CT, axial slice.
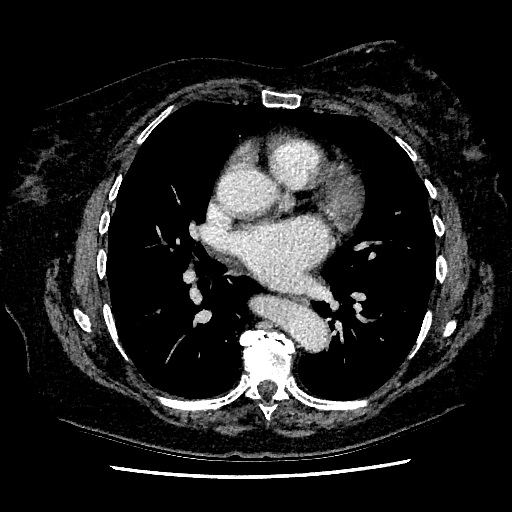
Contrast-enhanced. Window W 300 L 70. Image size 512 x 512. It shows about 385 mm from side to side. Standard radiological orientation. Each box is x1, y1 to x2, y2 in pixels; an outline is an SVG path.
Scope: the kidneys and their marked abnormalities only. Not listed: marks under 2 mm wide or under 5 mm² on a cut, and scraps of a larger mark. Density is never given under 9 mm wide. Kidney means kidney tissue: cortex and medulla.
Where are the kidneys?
The slice lies above the level of the kidneys, by about 7 cm; no kidney tissue is cut.
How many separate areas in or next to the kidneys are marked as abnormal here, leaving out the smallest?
None.